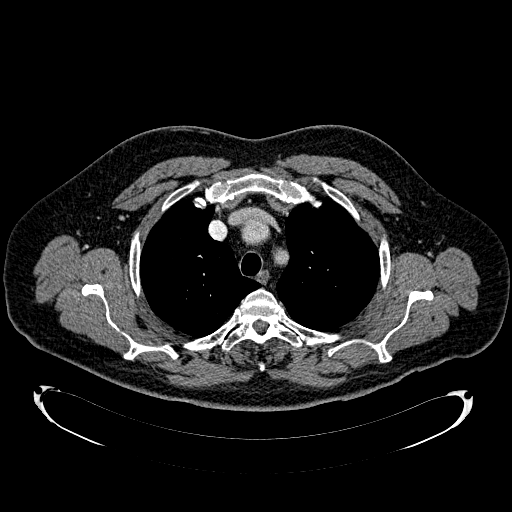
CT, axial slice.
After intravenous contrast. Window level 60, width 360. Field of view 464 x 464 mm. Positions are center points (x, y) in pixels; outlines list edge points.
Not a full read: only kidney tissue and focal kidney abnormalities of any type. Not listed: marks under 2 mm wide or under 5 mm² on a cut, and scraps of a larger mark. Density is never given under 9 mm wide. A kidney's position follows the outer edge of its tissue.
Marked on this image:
No kidney is on this slice, which lies about 23 cm above the level of the kidneys.